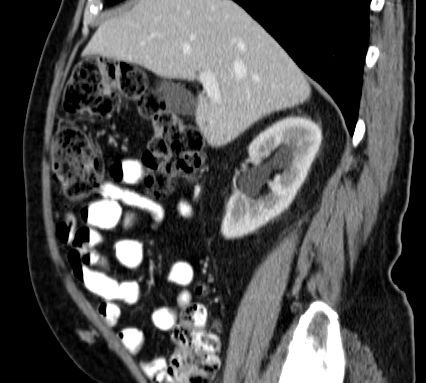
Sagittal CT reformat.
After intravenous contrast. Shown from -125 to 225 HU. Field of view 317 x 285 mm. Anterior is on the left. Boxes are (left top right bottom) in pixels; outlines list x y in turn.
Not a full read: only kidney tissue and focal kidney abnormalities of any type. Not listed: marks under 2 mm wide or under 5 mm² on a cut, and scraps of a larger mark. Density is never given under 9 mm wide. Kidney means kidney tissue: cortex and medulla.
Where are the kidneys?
Right kidney (220 113 324 241).
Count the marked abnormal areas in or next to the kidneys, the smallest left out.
None.
The right kidney shows no marked focal lesion here.